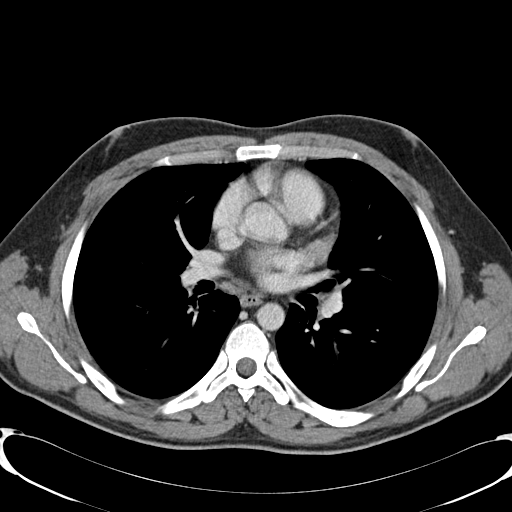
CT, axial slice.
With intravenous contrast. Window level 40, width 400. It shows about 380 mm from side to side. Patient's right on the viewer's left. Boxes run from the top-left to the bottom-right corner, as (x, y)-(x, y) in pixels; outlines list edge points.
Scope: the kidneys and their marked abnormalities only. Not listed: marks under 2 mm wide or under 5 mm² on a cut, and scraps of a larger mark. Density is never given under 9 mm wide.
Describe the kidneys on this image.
The slice lies above the level of the kidneys, by about 13 cm; no kidney tissue is cut.